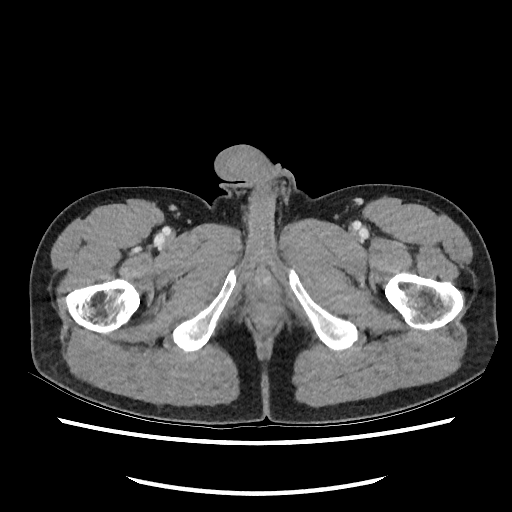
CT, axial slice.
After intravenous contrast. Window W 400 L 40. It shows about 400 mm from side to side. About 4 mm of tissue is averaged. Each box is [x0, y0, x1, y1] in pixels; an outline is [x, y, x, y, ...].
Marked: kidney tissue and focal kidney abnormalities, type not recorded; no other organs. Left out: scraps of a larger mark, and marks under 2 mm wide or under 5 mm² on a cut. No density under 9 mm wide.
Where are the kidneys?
The slice lies below the level of the kidneys, by about 24 cm; no kidney tissue is cut.
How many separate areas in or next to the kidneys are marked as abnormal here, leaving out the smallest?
None.